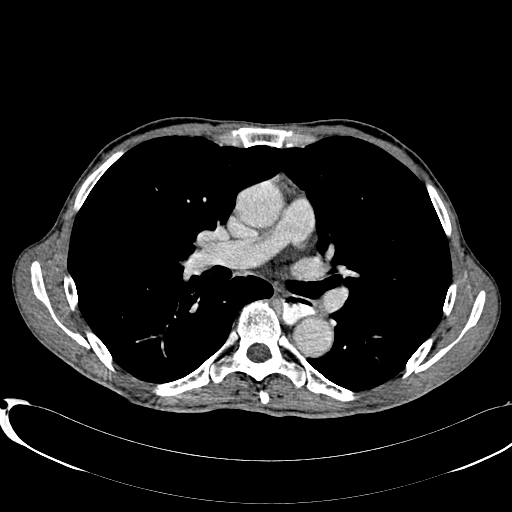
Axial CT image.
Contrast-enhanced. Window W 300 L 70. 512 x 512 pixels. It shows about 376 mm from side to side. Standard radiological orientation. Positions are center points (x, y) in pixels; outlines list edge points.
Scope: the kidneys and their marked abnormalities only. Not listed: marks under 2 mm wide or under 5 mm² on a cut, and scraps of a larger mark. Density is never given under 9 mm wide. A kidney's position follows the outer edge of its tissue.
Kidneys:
The slice lies above the level of the kidneys, by roughly 13 cm; no kidney tissue is cut.